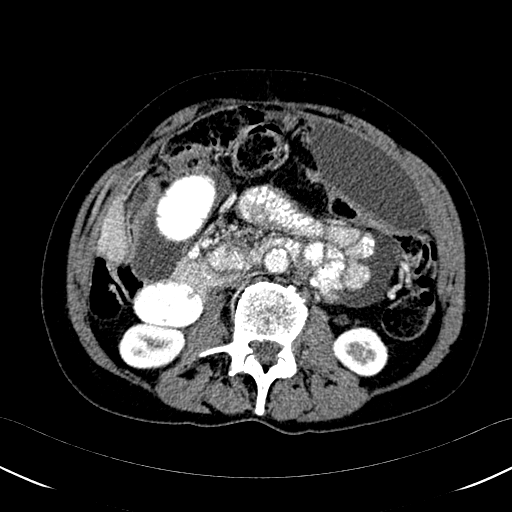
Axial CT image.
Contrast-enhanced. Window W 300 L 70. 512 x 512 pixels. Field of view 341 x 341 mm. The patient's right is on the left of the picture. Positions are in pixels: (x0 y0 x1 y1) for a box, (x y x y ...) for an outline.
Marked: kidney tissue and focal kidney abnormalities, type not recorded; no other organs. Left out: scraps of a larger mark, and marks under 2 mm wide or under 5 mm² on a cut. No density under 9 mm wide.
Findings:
Right kidney (119 323 186 369), cut through its lower pole. Left kidney (333 325 389 377); the slice crosses its lower pole.
No focal lesion is recorded in either kidney on this cut.